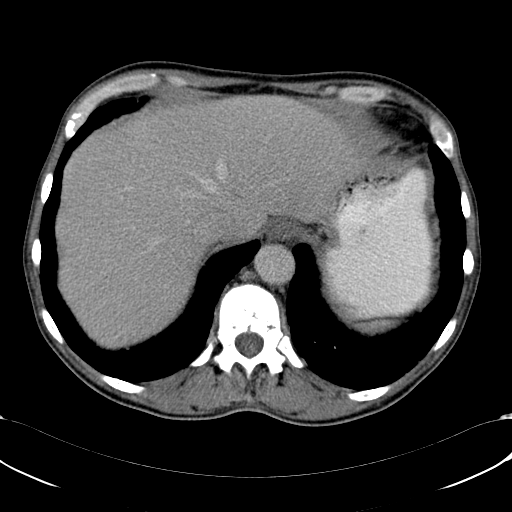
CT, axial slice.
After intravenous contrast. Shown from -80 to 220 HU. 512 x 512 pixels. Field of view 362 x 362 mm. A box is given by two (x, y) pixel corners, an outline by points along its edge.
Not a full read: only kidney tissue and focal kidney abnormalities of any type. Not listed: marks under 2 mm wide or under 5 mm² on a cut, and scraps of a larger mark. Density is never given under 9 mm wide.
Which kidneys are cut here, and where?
No kidney is on this slice, which lies less than 3 cm above the level of the kidneys.
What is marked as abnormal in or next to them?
None.